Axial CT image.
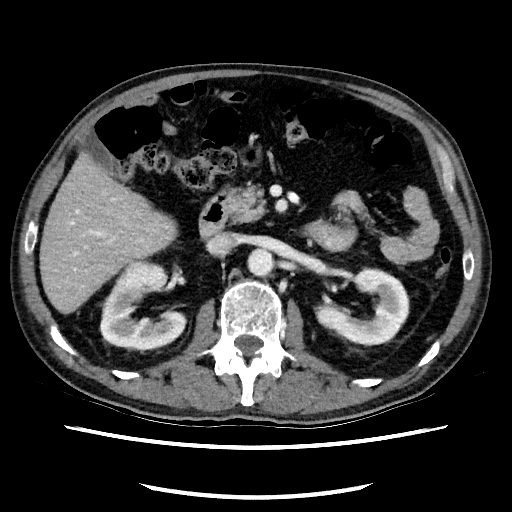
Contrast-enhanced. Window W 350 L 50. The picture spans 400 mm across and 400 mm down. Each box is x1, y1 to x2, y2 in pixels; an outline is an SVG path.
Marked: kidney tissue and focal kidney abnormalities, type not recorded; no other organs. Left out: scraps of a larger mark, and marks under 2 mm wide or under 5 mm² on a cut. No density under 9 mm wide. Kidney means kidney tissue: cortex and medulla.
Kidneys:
The right renal parenchyma is at x1=99 y1=260 x2=188 y2=351, at the level of its interpolar region. The left renal parenchyma is at x1=314 y1=267 x2=410 y2=346; the slice crosses its interpolar region.